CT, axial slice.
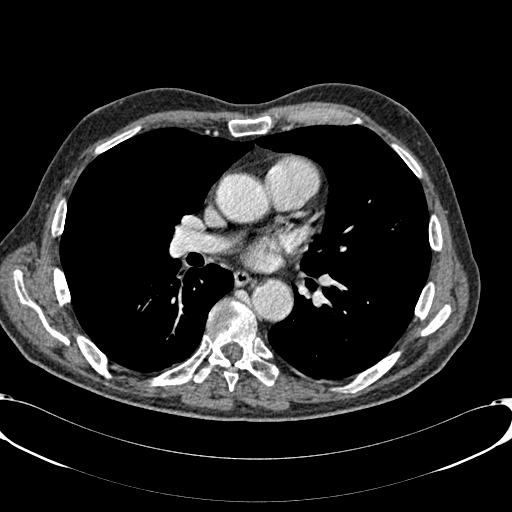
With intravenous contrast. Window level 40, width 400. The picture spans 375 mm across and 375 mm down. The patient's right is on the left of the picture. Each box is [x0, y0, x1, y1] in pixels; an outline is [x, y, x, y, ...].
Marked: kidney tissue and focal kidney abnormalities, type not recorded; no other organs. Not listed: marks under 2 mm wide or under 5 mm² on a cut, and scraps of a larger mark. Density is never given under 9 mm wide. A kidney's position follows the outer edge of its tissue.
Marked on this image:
This slice is roughly 13 cm above the level of the kidneys and shows no kidney.